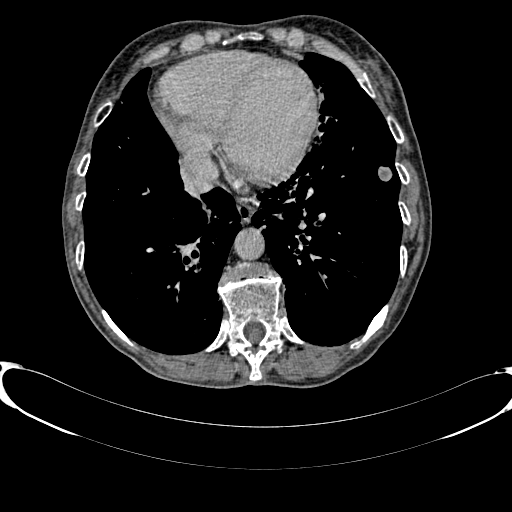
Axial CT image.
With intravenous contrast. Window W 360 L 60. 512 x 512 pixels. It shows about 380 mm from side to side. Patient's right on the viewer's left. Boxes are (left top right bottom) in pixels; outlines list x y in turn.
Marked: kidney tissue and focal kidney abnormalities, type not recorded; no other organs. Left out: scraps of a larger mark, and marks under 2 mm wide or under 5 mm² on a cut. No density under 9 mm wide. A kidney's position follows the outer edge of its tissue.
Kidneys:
No kidney is on this slice, which lies about 3 cm above the level of the kidneys.